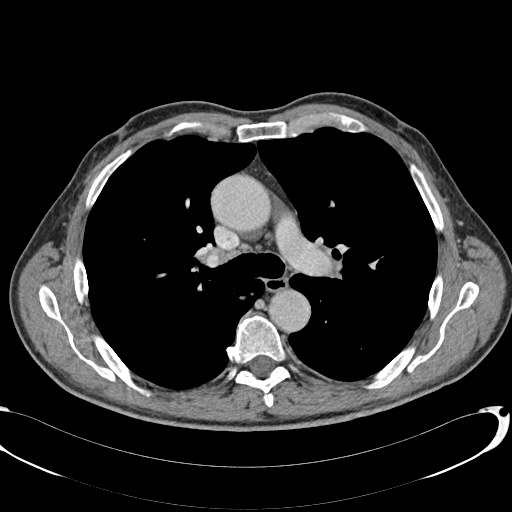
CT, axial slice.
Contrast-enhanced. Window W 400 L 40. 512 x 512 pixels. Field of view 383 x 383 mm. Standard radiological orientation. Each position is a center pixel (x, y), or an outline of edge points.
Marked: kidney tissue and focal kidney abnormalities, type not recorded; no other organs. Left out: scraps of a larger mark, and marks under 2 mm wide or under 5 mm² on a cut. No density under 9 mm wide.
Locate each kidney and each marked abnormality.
The slice lies above the level of the kidneys, by about 19 cm; no kidney tissue is cut.